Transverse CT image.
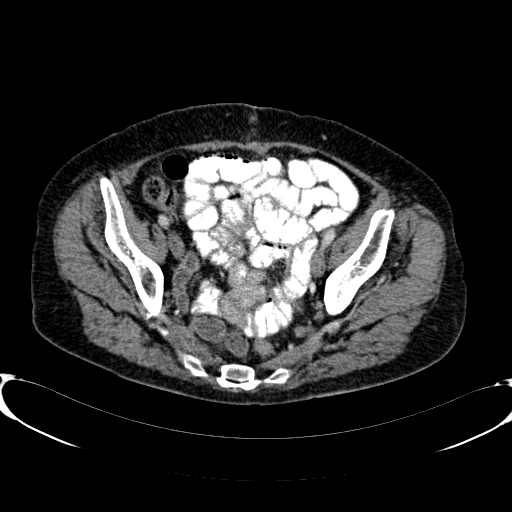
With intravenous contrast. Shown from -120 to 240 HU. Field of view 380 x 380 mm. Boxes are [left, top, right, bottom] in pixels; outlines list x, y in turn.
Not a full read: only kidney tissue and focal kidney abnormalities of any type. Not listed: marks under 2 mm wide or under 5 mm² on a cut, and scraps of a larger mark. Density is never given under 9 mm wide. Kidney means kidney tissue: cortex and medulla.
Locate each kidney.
No kidney is on this slice, which lies roughly 7 cm below the level of the kidney.
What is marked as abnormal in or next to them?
None.